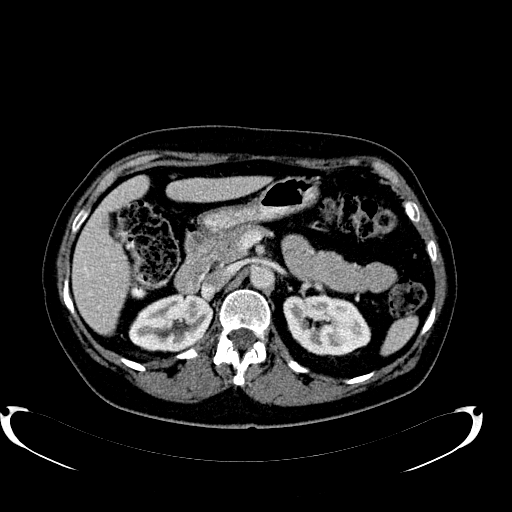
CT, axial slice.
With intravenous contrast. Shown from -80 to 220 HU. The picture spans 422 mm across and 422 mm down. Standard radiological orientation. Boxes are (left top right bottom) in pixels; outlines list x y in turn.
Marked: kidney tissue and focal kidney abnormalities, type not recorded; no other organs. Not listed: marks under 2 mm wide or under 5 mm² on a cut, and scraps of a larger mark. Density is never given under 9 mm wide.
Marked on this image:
Right kidney tissue: (129 293 215 353); the slice crosses its mid portion. Left kidney (281 293 372 357).
No lesion is recorded in either kidney on this cut.